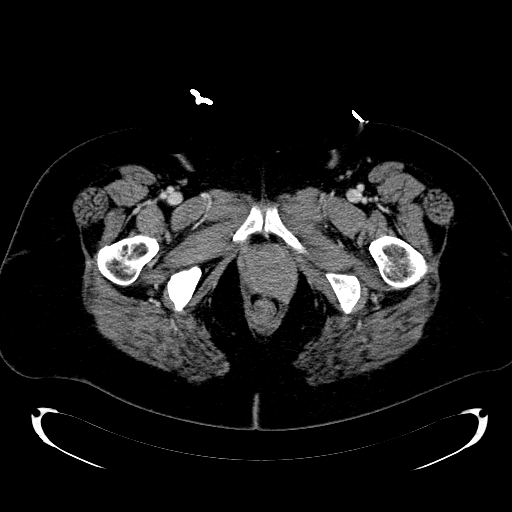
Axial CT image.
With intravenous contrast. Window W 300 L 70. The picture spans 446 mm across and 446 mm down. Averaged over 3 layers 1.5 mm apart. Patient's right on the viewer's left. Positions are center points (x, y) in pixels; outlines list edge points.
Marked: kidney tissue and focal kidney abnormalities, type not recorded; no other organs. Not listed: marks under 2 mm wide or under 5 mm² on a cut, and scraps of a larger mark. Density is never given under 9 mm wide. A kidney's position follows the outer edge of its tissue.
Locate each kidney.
This slice is roughly 19 cm below the level of the kidneys and shows no kidney.
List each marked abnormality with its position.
None.